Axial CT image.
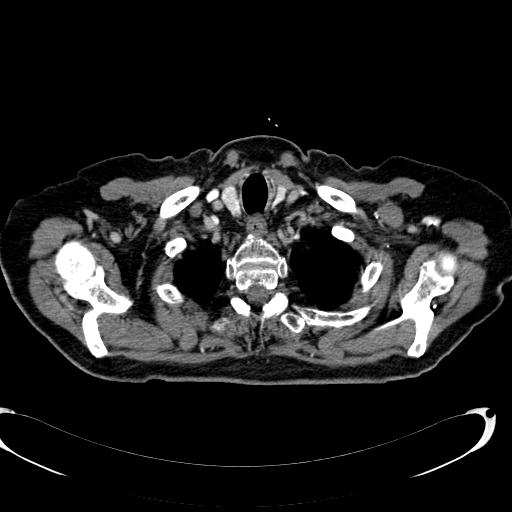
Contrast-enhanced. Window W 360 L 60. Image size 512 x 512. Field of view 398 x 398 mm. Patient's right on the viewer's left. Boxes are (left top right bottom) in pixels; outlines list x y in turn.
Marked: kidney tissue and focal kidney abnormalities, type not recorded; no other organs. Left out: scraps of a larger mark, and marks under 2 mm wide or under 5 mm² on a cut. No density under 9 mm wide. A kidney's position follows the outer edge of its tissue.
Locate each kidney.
The slice lies above the level of the kidneys, by roughly 24 cm; no kidney tissue is cut.
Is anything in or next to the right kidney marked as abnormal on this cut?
No.
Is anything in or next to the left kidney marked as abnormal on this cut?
No.